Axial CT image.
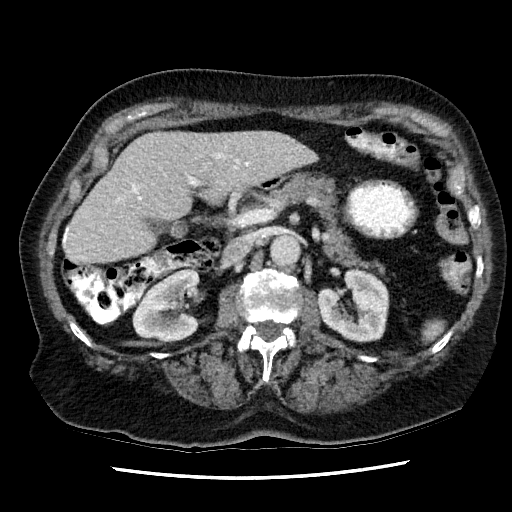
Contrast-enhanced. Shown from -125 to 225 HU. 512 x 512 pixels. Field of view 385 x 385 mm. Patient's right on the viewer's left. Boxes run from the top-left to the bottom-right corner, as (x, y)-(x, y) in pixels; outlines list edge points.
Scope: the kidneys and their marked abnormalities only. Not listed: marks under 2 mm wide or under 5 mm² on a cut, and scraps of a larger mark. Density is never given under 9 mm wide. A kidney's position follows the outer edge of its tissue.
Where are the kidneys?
Right kidney (132, 268)-(201, 344); the slice crosses its interpolar region. Left kidney tissue: (316, 268)-(391, 344).
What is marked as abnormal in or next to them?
No focal abnormality is marked in either kidney on this image.